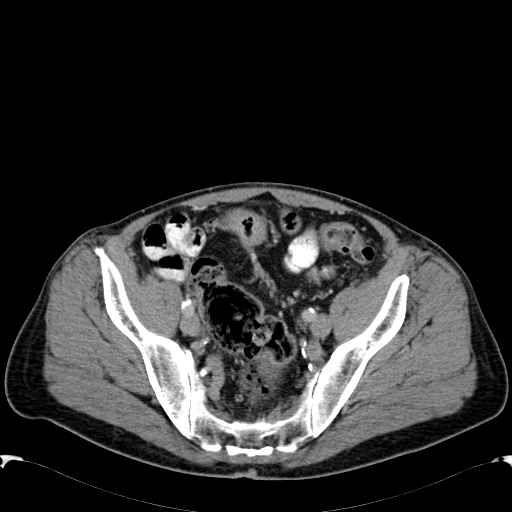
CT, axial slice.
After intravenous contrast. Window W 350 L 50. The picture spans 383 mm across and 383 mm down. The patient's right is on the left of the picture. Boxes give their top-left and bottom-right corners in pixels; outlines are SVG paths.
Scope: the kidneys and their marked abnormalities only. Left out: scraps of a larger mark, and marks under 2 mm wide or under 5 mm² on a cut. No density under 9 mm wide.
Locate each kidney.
This slice is roughly 11 cm below the level of the kidneys and shows no kidney.
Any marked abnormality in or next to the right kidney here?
No.
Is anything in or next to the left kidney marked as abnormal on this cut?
No.